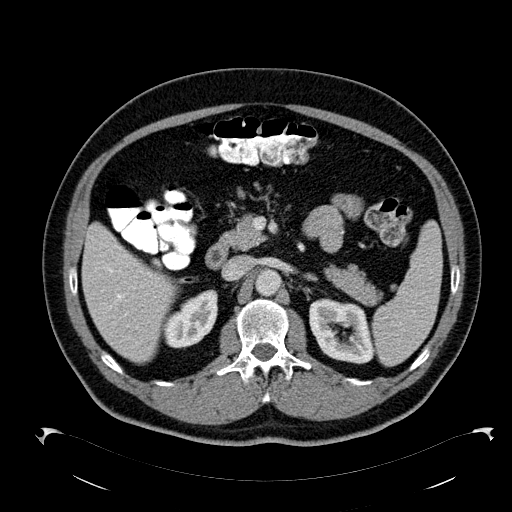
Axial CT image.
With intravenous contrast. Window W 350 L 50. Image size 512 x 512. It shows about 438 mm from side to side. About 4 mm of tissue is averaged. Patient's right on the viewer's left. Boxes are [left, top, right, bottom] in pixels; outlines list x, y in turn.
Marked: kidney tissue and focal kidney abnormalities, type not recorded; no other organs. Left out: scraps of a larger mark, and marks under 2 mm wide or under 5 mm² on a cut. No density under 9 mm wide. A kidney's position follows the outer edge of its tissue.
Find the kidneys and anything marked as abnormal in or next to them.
Right kidney [164, 289, 219, 350], at the level of its upper pole. Left kidney [307, 298, 374, 366].
No focal abnormality is marked in either kidney on this image.